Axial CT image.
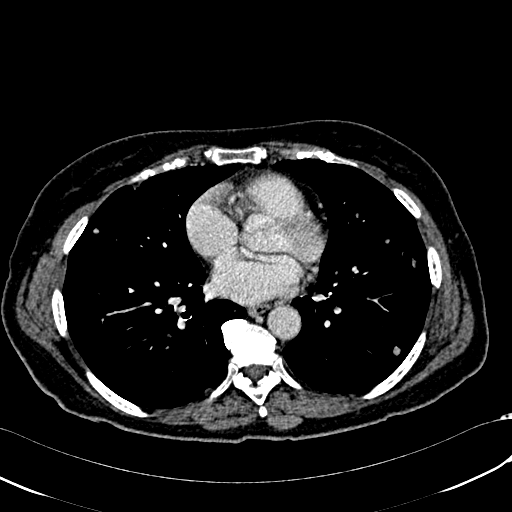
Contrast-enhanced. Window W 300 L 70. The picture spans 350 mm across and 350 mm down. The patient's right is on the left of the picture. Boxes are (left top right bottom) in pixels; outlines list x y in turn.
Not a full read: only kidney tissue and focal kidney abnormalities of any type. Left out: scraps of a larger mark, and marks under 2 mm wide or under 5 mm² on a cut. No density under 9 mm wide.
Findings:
No kidney is on this slice, which lies roughly 11 cm above the level of the kidneys.